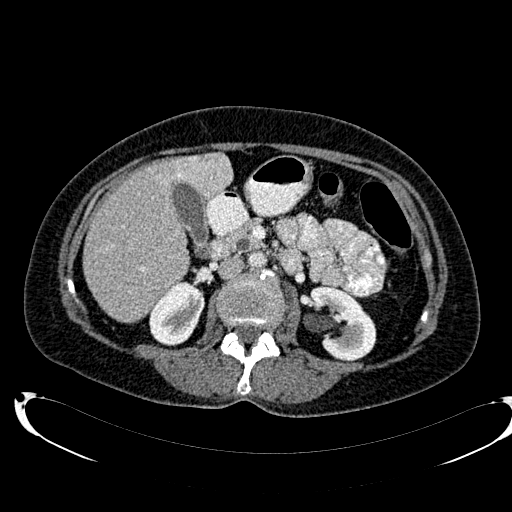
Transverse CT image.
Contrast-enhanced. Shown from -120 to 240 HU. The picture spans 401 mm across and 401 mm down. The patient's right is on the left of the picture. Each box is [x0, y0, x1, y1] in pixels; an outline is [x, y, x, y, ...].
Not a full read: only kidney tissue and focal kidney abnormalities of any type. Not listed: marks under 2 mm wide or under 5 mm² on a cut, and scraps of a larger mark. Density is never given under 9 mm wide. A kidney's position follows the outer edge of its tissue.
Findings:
The right renal parenchyma is at [148, 281, 207, 347], cut through its upper third. Left kidney tissue: [310, 285, 378, 362]; the slice crosses its middle third.
No focal abnormality is marked in either kidney on this image.